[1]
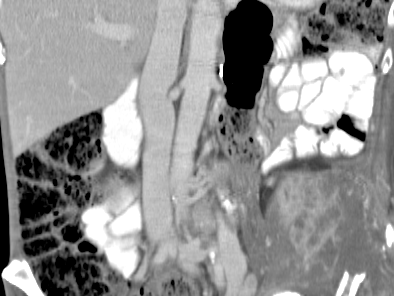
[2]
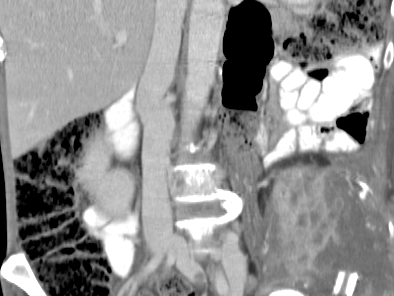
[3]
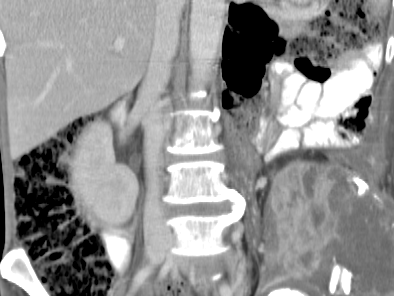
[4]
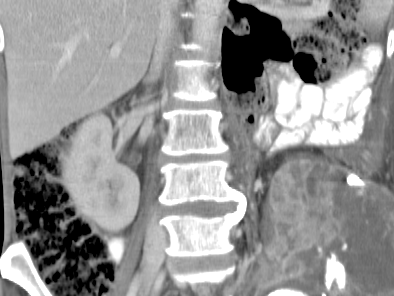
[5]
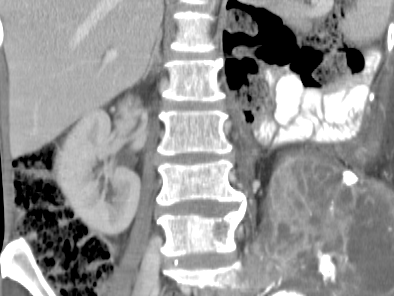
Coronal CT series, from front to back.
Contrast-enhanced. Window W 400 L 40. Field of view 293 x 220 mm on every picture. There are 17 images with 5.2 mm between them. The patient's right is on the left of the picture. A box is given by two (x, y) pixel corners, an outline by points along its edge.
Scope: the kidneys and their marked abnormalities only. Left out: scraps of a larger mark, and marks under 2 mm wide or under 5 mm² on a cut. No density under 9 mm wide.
The right kidney comes into view on image 1. Image 1: right kidney (106, 179)-(126, 197). Images 1 to 5: no lesion recorded.
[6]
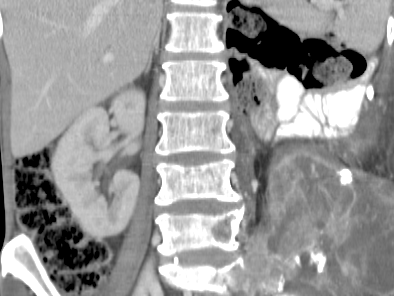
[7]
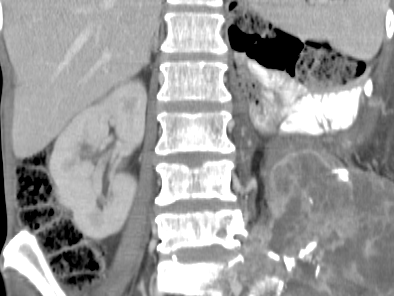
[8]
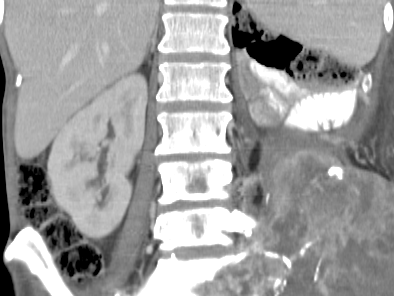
Image 7: right kidney (48, 79)-(149, 242). No lesion is marked on images 6 to 8.
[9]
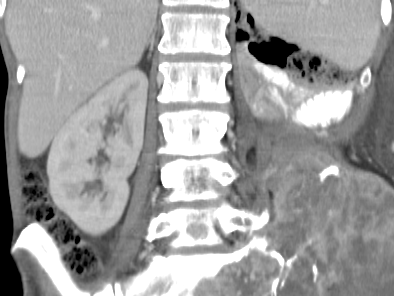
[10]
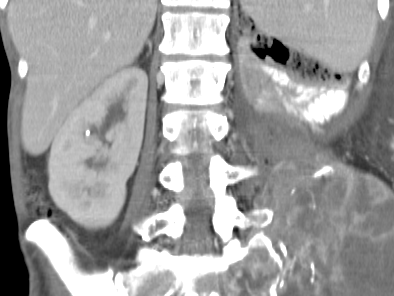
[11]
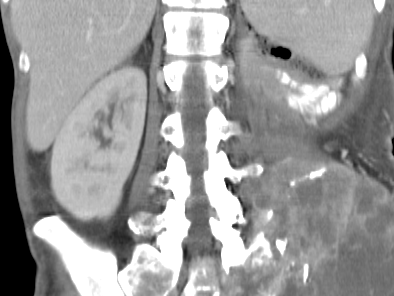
Image 9: right kidney (46, 68)-(150, 236). Images 9 to 11: no lesion recorded.
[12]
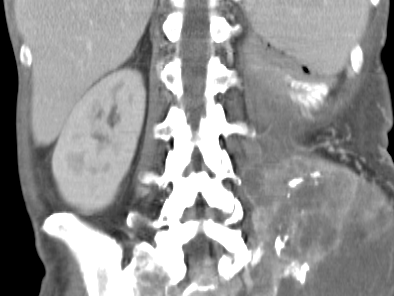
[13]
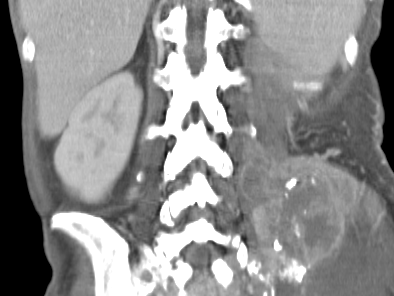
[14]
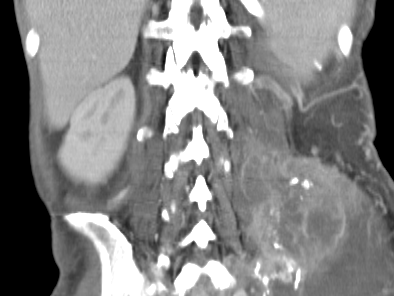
On image 13, right kidney (53, 71)-(144, 202). Images 12 to 14: no lesion recorded.
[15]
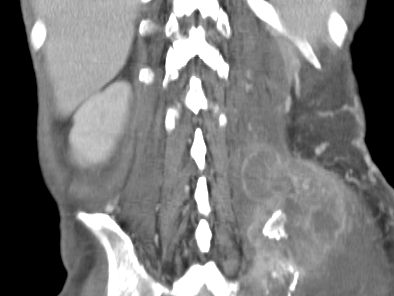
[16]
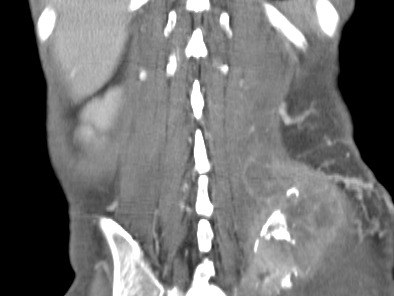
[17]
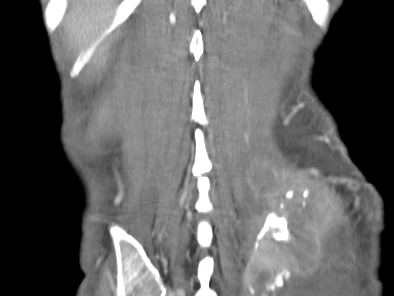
No lesion is marked on images 15 to 17. Right kidney: last seen on image 16.
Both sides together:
Right kidney: about 13 cm long, about 280 mL of kidney tissue, no marked lesions.
The left kidney is absent.